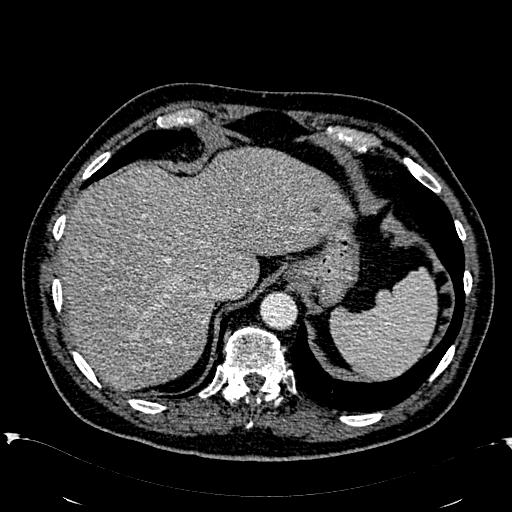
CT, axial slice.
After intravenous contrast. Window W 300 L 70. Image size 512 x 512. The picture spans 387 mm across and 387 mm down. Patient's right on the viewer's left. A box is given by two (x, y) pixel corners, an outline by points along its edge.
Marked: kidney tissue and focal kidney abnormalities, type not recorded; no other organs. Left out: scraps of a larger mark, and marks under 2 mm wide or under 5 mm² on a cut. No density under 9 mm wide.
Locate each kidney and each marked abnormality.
No kidney is on this slice, which lies less than 3 cm above the level of the kidneys.